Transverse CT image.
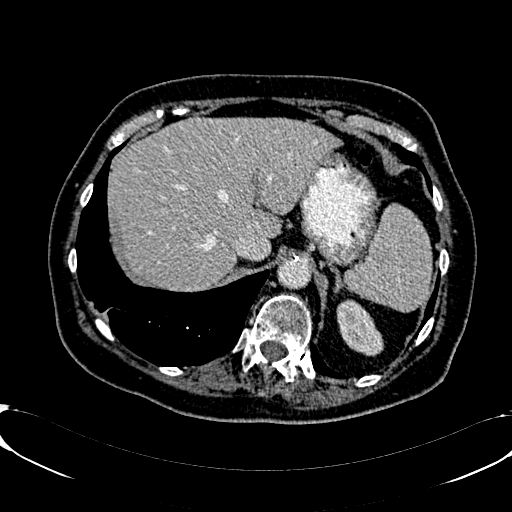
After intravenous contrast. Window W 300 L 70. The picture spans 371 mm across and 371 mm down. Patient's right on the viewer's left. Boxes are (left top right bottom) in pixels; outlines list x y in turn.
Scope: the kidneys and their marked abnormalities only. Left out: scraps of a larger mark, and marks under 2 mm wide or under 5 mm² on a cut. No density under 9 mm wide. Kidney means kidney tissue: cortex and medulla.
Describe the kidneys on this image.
No right kidney on this image. Left kidney tissue: outline (347 300 355 301 359 304 371 318 378 332 383 338 384 346 379 354 373 356 362 355 351 347 342 337 337 317 337 308 342 302), at the level of its upper third.
No abnormality is recorded in the left kidney on this cut.